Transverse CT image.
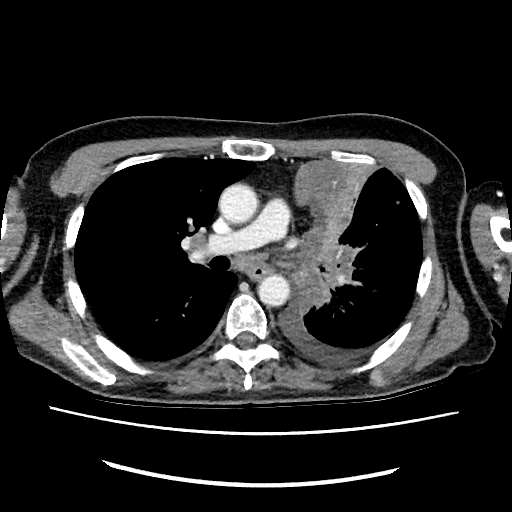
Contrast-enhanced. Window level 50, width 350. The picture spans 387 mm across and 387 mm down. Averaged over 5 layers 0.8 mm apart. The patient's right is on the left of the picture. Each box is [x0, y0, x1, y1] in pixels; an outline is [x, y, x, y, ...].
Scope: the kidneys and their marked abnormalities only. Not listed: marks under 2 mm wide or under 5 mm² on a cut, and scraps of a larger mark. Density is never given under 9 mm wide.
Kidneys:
No kidney is on this slice, which lies about 17 cm above the level of the kidney.